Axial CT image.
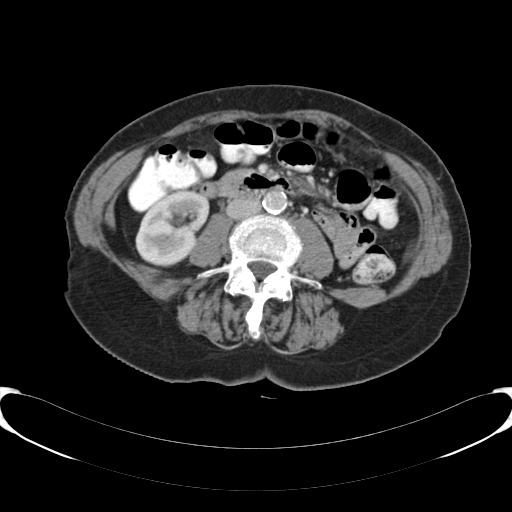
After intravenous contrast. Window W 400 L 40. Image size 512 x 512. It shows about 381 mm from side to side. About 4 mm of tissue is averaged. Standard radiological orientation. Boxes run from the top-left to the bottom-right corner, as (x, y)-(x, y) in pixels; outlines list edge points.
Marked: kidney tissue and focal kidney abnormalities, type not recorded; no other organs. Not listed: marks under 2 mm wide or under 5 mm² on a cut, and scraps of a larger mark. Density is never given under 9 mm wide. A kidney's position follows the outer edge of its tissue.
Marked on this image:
Right kidney (134, 190)-(211, 267). The left kidney is not seen on this cut.
The right kidney shows no marked focal abnormality here.